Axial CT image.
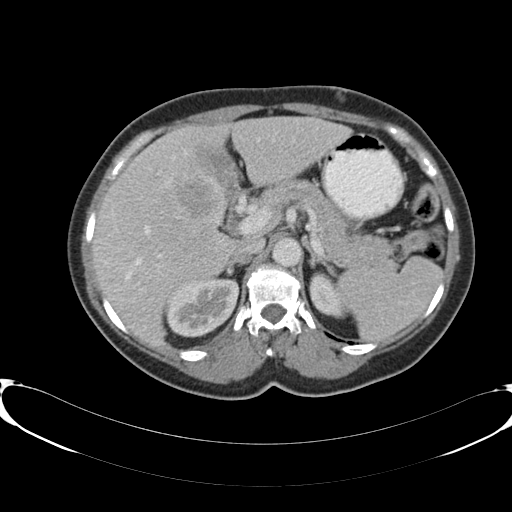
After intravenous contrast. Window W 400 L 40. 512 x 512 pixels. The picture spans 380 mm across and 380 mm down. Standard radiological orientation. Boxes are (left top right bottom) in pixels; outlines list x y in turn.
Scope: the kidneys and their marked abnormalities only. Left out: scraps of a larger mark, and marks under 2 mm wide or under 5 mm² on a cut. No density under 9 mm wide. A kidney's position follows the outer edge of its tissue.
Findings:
Right kidney tissue: outline (206 279 229 279 233 280 238 284 239 294 238 299 236 301 236 305 234 306 233 310 228 314 228 317 222 322 221 325 219 325 216 329 210 331 209 333 202 335 201 337 183 337 182 335 174 333 171 330 170 326 168 325 167 319 168 300 170 299 172 292 176 290 182 283 197 282 198 280), cut through its upper third. Left kidney tissue: outline (317 272 330 276 331 279 333 280 335 291 337 292 344 304 345 309 344 318 337 318 334 317 333 315 322 313 313 305 309 288 311 278), at the level of its upper third.
No abnormality is recorded in the left kidney on this cut.